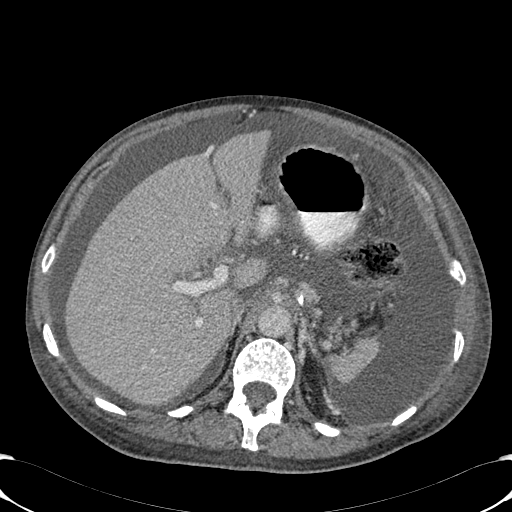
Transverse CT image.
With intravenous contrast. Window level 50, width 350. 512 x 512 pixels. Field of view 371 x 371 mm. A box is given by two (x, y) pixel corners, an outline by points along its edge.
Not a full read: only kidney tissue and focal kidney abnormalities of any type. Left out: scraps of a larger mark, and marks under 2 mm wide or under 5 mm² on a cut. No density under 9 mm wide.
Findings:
No kidney is on this slice, which lies less than 3 cm above the level of the kidneys.